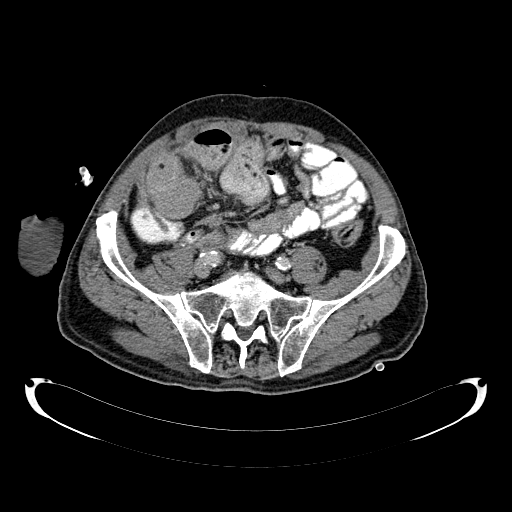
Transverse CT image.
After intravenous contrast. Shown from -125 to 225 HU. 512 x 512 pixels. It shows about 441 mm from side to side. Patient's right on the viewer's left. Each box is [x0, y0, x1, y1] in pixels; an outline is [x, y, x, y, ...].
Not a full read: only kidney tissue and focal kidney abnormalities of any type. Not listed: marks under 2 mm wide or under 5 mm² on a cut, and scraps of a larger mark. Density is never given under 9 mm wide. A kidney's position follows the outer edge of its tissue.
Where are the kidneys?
The slice lies below the level of the kidneys, by roughly 3 cm; no kidney tissue is cut.
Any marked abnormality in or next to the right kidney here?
No.
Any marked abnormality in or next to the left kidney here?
No.